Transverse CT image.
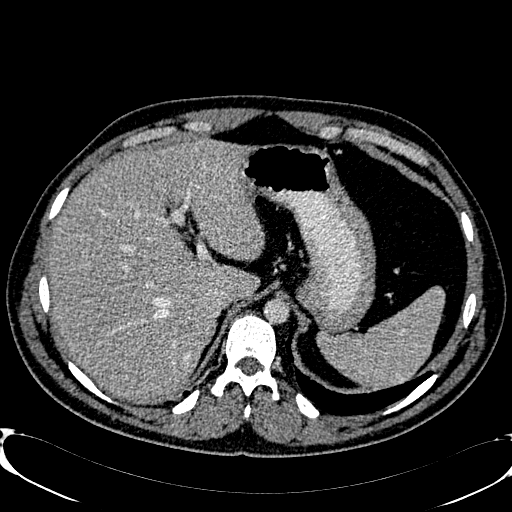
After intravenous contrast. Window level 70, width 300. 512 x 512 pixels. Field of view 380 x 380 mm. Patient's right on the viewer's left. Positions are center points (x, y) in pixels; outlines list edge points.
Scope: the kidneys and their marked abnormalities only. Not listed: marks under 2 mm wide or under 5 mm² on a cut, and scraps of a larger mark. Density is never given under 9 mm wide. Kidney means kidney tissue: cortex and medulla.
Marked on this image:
No kidney is on this slice, which lies less than 3 cm above the level of the kidneys.